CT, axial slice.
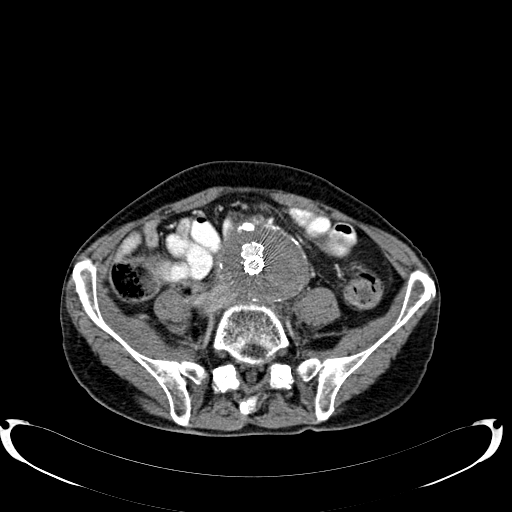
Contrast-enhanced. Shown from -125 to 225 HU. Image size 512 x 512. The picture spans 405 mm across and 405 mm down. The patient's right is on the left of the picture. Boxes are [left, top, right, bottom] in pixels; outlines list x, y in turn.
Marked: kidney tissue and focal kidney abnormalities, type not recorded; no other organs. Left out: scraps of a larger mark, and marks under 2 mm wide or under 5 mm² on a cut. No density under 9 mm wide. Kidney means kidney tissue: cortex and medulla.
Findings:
This slice is about 4 cm below the level of the kidney and shows no kidney.